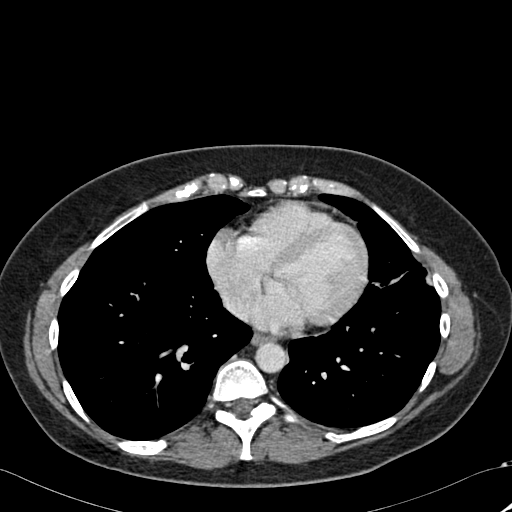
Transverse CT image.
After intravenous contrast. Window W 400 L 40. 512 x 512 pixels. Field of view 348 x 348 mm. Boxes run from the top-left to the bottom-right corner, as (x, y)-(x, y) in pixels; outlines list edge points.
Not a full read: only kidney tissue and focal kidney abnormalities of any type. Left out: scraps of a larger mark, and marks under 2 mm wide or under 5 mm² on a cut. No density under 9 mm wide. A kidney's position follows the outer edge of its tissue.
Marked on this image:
The slice lies above the level of the kidneys, by about 7 cm; no kidney tissue is cut.